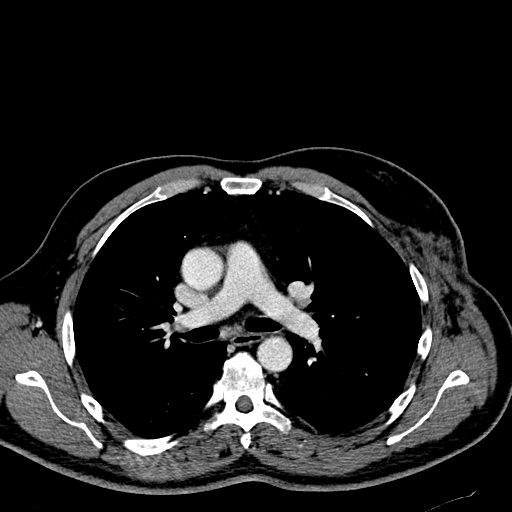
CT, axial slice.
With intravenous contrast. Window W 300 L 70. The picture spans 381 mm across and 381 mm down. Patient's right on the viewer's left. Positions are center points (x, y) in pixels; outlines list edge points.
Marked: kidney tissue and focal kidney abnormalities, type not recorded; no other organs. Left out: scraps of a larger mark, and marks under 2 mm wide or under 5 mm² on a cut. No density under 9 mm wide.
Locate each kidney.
No kidney is on this slice, which lies about 16 cm above the level of the kidneys.
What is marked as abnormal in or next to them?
None.